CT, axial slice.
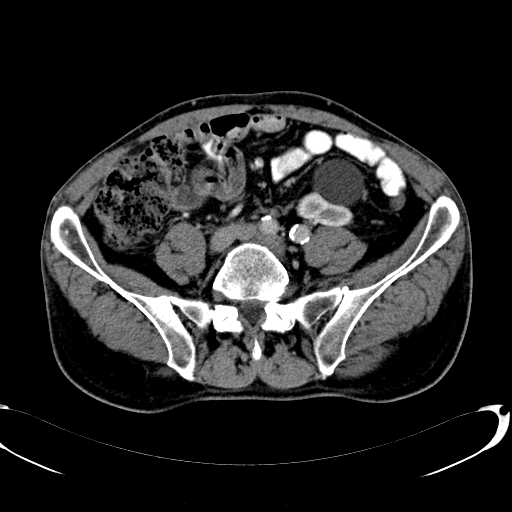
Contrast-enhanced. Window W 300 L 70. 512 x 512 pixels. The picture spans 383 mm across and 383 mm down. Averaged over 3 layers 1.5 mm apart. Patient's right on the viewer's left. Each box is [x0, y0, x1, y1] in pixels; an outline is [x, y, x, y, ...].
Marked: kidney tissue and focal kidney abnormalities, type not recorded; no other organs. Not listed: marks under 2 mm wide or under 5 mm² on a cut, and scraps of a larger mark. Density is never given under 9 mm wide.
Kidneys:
The right kidney is not seen on this cut. Left kidney tissue: outline [312, 193, 317, 194, 330, 204, 339, 205, 348, 209, 351, 214, 350, 221, 342, 226, 328, 226, 314, 219, 302, 218, 303, 217, 298, 212, 298, 206, 304, 198], cut through its lower pole.
The left kidney shows no marked abnormality here.